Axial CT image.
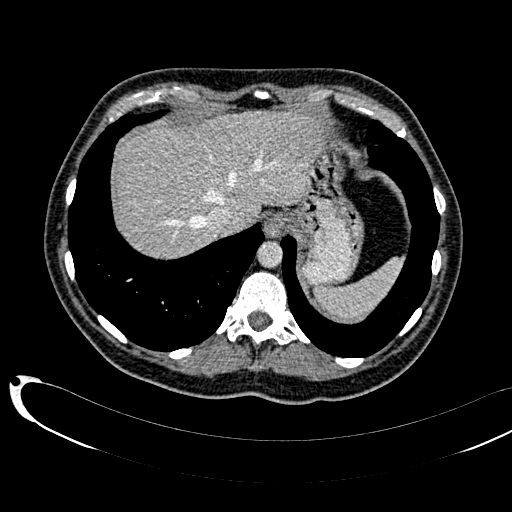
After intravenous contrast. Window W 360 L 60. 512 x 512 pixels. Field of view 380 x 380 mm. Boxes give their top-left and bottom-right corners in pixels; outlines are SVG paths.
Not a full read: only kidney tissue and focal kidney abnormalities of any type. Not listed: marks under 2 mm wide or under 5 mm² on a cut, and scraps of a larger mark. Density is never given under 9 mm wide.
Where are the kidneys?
This slice is roughly 3 cm above the level of the kidneys and shows no kidney.
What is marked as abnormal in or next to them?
None.